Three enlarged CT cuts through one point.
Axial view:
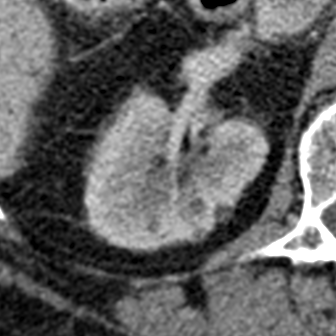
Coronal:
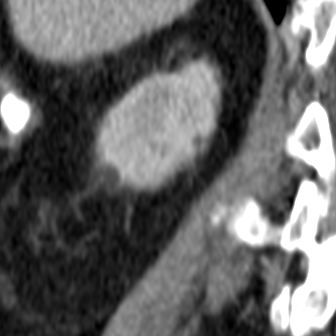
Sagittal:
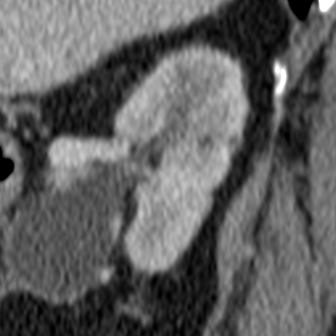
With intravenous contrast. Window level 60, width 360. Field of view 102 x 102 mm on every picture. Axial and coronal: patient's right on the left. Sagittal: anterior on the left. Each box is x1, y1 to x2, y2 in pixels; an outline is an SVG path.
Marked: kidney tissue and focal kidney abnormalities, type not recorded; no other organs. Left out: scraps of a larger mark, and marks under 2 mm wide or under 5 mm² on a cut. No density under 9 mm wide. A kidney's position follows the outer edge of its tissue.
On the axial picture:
Right kidney tissue: outline M135 85H145L148 91L152 95H157L161 99V104L172 112V118L167 126L166 135L161 142V150L159 152V165L166 172L184 174L190 165V160L195 157L198 141L209 127L223 119H239L247 124L256 125L259 128V133L267 141V157L264 163L259 166L256 176L246 184L235 205L221 203L214 208V226L209 231L204 227H198L190 235V240L160 246L152 251H133L104 240L90 226V211L87 206V169L93 155L95 142L100 139L103 128L113 118L114 112L121 105L122 98L128 95Z.
[{"finding": "focal lesion", "kidney": "right", "site": "posteromedial part", "size": "6 x 5 mm", "location": "x1=188 y1=196 x2=210 y2=218"},
{"finding": "focal lesion", "kidney": "right", "site": "posteromedial part", "size": "5 x 4 mm", "location": "x1=189 y1=225 x2=208 y2=242"},
{"finding": "focal lesion", "kidney": "right", "site": "posteromedial part", "size": "8 x 6 mm", "location": "x1=212 y1=201 x2=237 y2=227"}]
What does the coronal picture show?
Right kidney tissue: outline M197 60L208 62L217 76V112L212 134L208 138L192 139L191 143L199 149L198 155L191 162H187L177 168L164 180L151 183L147 186L123 181L119 170L105 160L100 151V134L108 112L124 94L134 85L142 82L149 74L172 73L182 66Z.
[{"finding": "focal lesion", "kidney": "right", "site": "lateral part", "size": "10 x 10 mm", "location": "x1=86 y1=160 x2=122 y2=194"},
{"finding": "focal lesion", "kidney": "right", "notes": "smaller than 5 mm in this plane", "location": "x1=189 y1=136 x2=207 y2=149"}]
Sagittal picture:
Right kidney x1=110 y1=40 x2=251 y2=283.
[{"finding": "focal lesion", "kidney": "right", "notes": "only its edge is cut here", "location": "x1=171 y1=66 x2=197 y2=85"},
{"finding": "focal lesion", "kidney": "right", "location": "x1=195 y1=135 x2=215 y2=150"},
{"finding": "focal lesion", "kidney": "right", "notes": "under 5 mm on this cut", "location": "x1=225 y1=135 x2=241 y2=150"}]
The focal lesion at x1=189 y1=225 x2=208 y2=242 (axial), x1=189 y1=136 x2=207 y2=149 (coronal) and x1=225 y1=135 x2=241 y2=150 (sagittal) is one and the same: right kidney, posteromedial upper pole, 5 x 4 x 3 mm (transverse x AP x craniocaudal).